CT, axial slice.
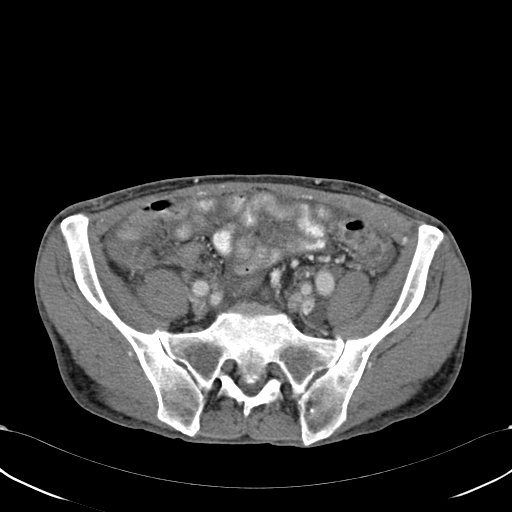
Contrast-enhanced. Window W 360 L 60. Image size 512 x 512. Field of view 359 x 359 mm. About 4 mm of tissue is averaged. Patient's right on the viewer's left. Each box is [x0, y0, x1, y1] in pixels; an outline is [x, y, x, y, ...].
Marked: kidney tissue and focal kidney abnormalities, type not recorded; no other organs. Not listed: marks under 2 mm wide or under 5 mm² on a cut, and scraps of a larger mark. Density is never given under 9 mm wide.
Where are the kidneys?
The slice lies below the level of the kidney, by roughly 6 cm; no kidney tissue is cut.
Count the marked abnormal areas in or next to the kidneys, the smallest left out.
None.